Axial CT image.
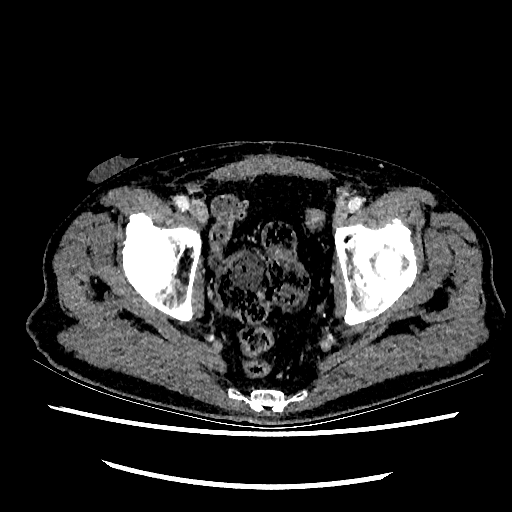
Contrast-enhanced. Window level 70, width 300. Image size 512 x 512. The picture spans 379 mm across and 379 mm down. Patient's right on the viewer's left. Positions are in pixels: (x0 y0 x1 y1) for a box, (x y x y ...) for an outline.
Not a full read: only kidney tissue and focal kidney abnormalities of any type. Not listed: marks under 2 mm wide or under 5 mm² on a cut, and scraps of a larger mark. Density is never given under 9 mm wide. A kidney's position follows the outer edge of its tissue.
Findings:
This slice is about 16 cm below the level of the kidneys and shows no kidney.